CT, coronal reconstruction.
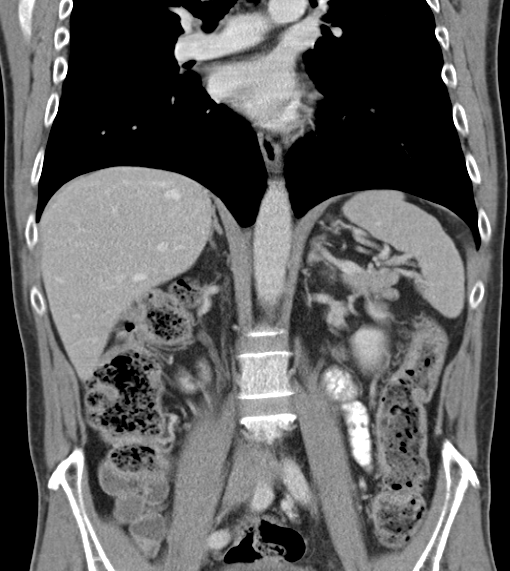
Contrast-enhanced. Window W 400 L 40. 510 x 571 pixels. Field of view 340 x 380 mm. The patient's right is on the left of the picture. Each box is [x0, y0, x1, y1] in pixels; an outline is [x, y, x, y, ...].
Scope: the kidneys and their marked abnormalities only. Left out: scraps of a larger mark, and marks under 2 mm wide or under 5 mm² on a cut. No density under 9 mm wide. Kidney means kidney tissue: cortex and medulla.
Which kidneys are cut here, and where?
The right kidney is not seen on this cut. Left kidney [350, 305, 388, 374].
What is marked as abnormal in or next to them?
The left kidney shows no marked focal lesion here.